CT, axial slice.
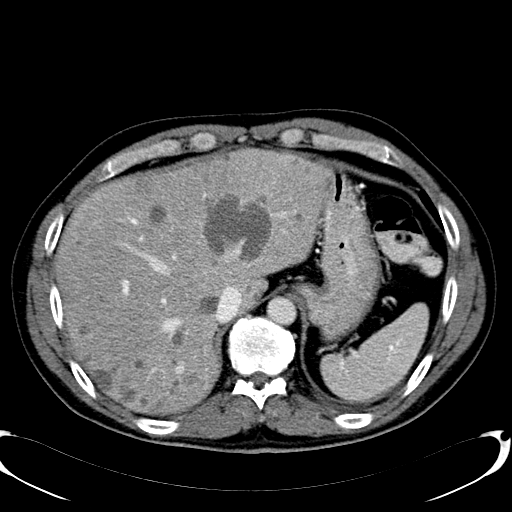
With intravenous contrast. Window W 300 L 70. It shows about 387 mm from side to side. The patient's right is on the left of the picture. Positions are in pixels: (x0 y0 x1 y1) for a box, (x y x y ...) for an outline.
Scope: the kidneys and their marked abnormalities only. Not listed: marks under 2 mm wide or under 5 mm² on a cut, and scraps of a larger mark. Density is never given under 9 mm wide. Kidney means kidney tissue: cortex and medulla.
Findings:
The slice lies above the level of the kidney, by less than 3 cm; no kidney tissue is cut.